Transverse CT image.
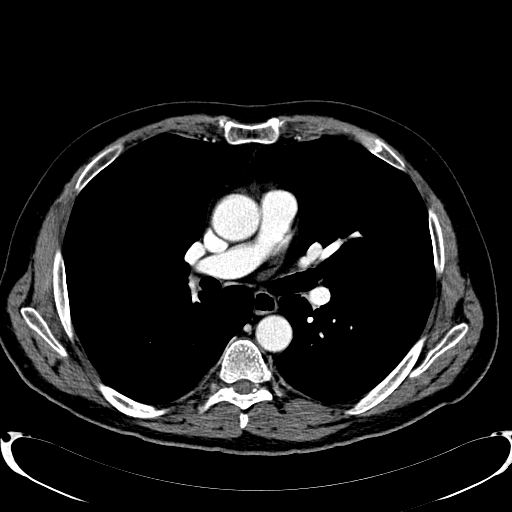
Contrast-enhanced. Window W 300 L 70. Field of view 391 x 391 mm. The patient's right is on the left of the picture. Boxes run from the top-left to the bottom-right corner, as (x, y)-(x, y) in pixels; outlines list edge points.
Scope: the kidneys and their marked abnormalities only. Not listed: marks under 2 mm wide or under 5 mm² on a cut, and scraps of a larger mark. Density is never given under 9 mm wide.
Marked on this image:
No kidney is on this slice, which lies about 17 cm above the level of the kidney.